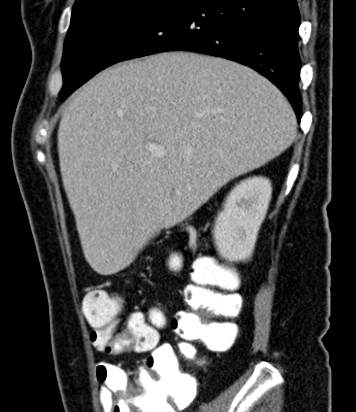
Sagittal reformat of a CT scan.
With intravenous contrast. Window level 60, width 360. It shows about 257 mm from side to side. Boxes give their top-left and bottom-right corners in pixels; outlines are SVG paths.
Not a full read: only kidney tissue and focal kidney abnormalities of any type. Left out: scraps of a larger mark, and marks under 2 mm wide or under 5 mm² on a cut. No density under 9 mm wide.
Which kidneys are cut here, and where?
Right kidney tissue: x1=211 y1=174 x2=274 y2=264.
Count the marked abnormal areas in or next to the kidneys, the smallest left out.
One.
Abnormality of the right kidney, at x1=236 y1=199 x2=245 y2=207; only its edge is cut here.